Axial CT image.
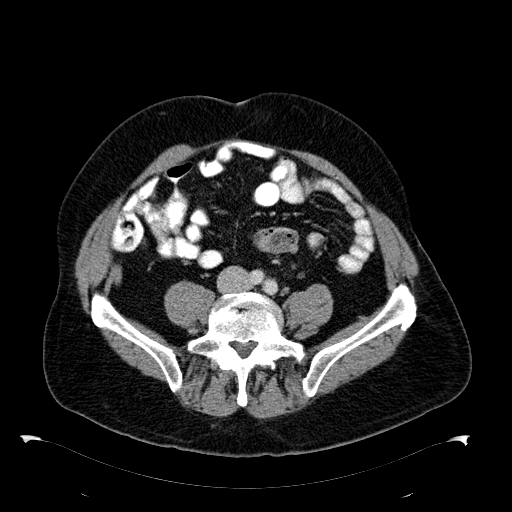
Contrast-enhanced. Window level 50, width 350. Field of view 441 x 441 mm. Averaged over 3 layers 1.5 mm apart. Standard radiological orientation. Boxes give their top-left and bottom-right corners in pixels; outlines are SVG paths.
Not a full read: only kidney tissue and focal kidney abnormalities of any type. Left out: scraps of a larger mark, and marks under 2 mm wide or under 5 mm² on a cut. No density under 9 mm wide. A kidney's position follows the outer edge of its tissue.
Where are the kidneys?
This slice is roughly 6 cm below the level of the kidneys and shows no kidney.
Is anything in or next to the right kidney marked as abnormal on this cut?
No.
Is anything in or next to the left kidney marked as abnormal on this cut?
No.